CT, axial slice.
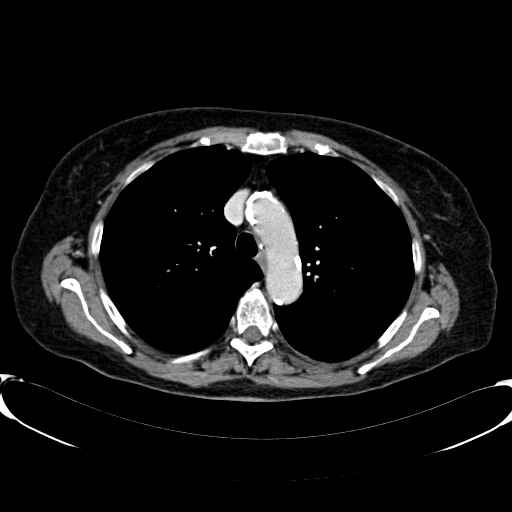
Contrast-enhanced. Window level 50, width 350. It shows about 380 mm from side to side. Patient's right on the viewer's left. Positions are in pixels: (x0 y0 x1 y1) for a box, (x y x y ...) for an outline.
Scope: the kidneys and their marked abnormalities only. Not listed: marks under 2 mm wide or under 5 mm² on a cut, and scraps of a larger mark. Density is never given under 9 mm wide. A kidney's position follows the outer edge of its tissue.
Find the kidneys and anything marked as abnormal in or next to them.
This slice is roughly 22 cm above the level of the kidney and shows no kidney.